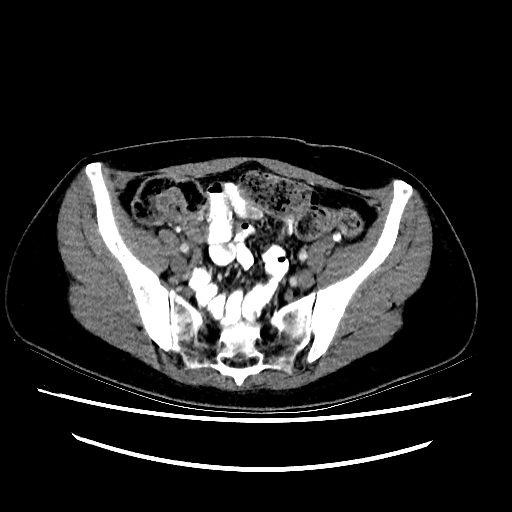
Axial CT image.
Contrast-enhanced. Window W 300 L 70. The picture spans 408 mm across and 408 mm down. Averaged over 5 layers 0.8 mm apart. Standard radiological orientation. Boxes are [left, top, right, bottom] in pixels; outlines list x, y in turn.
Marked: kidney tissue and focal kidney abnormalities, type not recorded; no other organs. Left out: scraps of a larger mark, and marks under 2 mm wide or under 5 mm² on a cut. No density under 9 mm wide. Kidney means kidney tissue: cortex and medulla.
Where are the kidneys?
No kidney is on this slice, which lies about 11 cm below the level of the kidneys.
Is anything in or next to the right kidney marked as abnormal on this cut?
No.
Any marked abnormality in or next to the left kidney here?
No.